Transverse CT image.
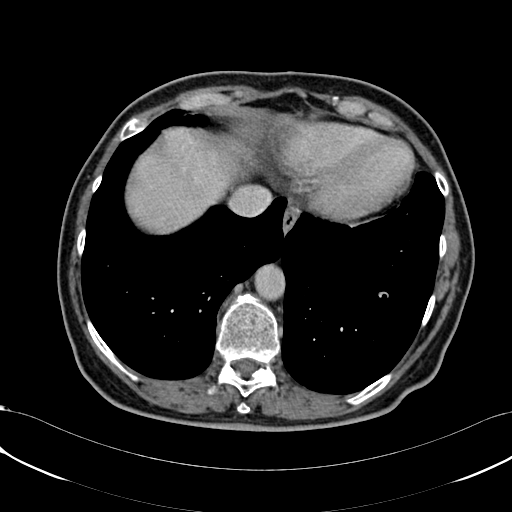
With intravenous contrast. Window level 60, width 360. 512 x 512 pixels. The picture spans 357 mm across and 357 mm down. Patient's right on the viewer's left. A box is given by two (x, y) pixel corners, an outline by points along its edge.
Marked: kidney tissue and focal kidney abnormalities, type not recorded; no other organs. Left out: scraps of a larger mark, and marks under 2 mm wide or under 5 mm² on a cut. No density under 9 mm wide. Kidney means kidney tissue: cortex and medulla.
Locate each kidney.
No kidney is on this slice, which lies about 8 cm above the level of the kidneys.
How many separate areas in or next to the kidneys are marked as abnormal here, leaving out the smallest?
None.